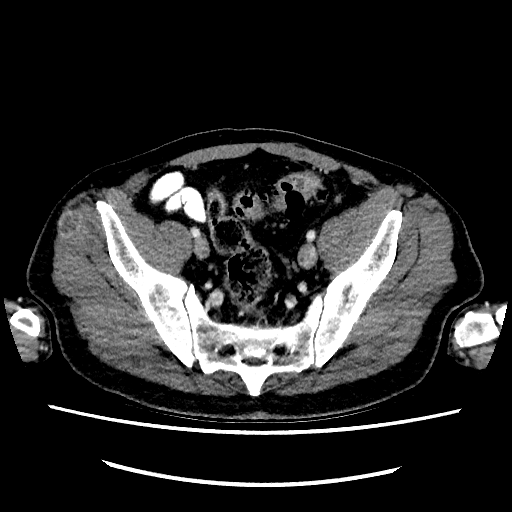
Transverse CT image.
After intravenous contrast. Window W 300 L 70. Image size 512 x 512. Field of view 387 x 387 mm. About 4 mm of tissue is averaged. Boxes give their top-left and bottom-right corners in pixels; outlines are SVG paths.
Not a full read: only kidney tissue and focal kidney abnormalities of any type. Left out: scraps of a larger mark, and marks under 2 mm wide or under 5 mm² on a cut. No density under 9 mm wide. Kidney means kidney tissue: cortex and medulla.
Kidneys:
No kidney is on this slice, which lies roughly 12 cm below the level of the kidney.